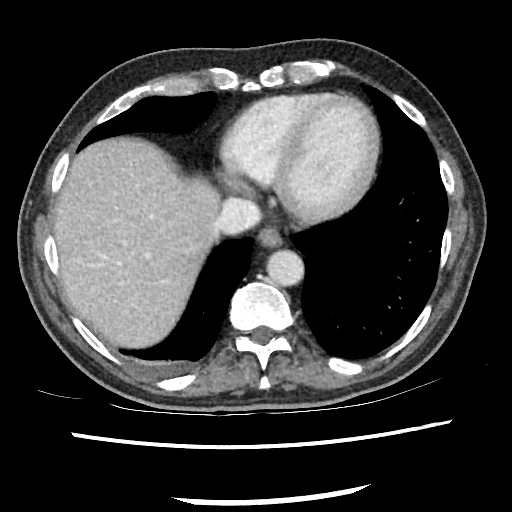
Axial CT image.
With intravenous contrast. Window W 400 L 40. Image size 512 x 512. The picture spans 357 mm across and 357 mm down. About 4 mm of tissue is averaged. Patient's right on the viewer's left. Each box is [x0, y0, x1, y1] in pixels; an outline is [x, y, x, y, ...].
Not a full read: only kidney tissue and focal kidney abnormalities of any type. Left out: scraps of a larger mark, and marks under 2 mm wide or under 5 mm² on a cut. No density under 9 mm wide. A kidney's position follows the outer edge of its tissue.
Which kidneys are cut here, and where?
The slice lies above the level of the kidneys, by about 5 cm; no kidney tissue is cut.
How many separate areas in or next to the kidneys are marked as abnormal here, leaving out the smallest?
None.